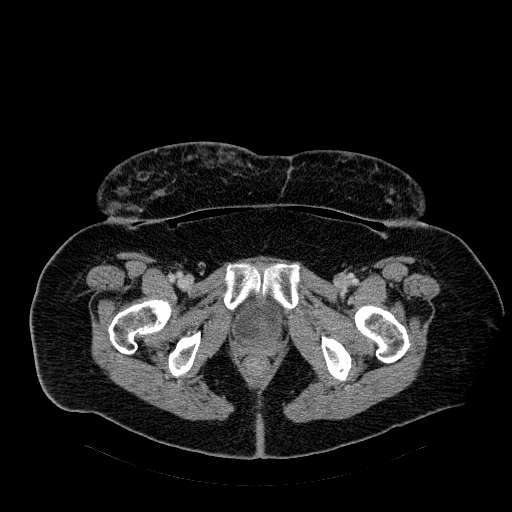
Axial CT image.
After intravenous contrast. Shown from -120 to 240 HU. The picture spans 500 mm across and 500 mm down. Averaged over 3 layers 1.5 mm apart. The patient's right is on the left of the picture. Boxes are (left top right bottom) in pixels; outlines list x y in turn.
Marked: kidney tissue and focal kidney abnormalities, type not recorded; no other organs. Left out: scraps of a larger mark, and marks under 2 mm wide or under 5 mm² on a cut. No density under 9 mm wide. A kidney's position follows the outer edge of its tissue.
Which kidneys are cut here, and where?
This slice is roughly 24 cm below the level of the kidneys and shows no kidney.
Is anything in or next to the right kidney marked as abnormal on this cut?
No.
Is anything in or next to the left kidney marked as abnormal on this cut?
No.